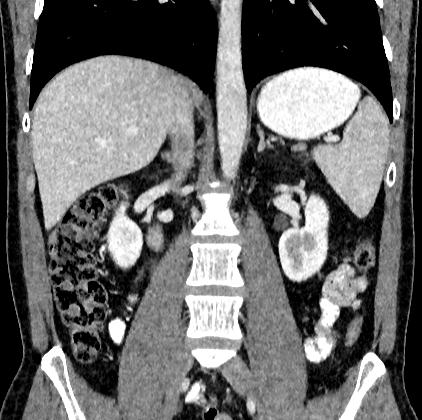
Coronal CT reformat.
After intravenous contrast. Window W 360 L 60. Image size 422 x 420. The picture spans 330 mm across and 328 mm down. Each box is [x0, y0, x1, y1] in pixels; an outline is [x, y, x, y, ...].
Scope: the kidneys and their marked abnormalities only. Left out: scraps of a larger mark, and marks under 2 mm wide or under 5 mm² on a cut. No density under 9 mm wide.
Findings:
The right renal parenchyma is at [106, 200, 145, 270]. Left kidney tissue: [277, 193, 331, 285].
No focal abnormality is marked in either kidney on this image.